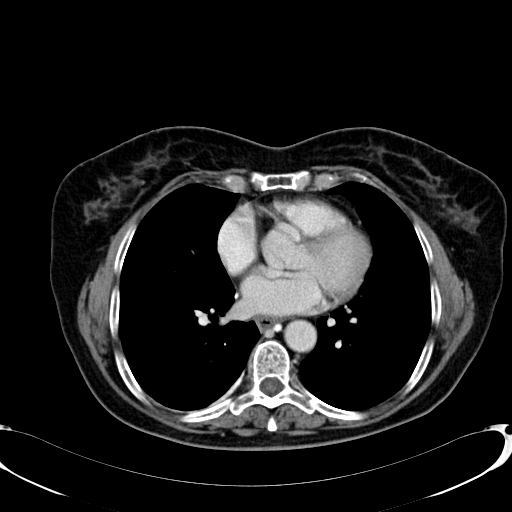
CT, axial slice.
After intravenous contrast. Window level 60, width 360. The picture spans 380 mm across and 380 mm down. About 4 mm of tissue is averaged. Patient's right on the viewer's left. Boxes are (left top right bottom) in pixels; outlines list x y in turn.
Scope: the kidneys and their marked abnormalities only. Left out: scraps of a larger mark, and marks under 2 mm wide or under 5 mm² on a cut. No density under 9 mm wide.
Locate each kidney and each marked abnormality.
This slice is roughly 10 cm above the level of the kidneys and shows no kidney.